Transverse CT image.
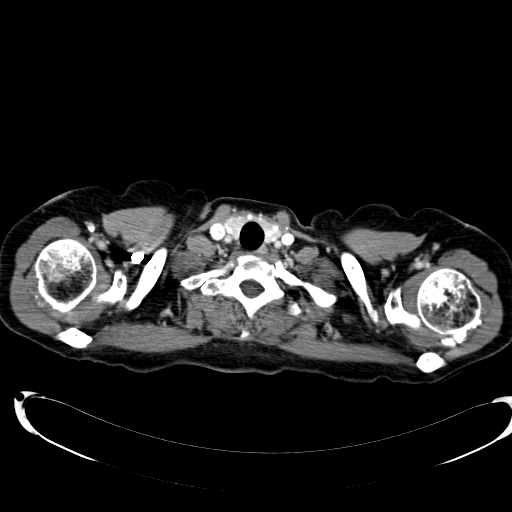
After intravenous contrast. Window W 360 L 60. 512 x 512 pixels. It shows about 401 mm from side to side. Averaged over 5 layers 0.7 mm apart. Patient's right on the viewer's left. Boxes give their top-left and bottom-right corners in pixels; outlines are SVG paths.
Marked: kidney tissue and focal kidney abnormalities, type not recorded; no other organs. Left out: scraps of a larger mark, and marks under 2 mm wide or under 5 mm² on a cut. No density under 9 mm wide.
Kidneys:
No kidney is on this slice, which lies about 28 cm above the level of the kidneys.